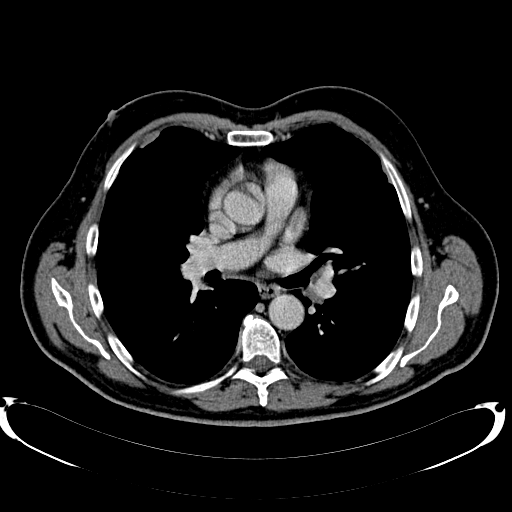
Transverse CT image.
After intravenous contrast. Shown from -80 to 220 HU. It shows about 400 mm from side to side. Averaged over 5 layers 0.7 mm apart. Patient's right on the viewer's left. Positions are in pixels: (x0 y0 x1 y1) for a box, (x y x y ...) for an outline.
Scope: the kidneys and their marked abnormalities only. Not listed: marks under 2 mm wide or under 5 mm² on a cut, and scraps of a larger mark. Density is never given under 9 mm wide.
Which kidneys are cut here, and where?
No kidney is on this slice, which lies roughly 12 cm above the level of the kidneys.
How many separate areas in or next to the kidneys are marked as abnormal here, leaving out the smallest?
None.